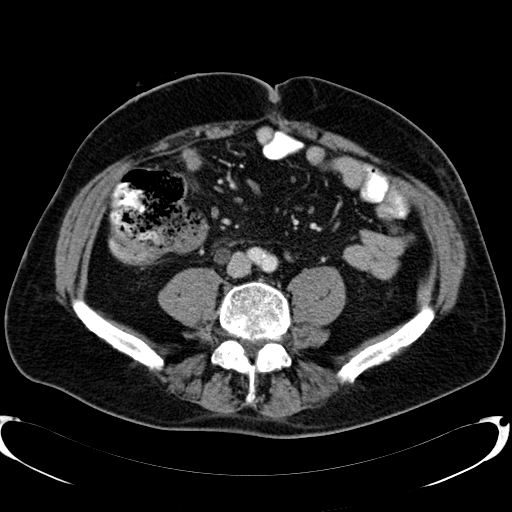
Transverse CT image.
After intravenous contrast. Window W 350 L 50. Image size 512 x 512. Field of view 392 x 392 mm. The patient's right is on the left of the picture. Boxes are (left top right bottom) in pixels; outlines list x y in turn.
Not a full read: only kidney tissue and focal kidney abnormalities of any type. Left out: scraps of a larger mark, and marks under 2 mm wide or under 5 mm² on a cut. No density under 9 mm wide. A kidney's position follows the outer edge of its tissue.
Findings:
This slice is less than 3 cm below the level of the kidneys and shows no kidney.